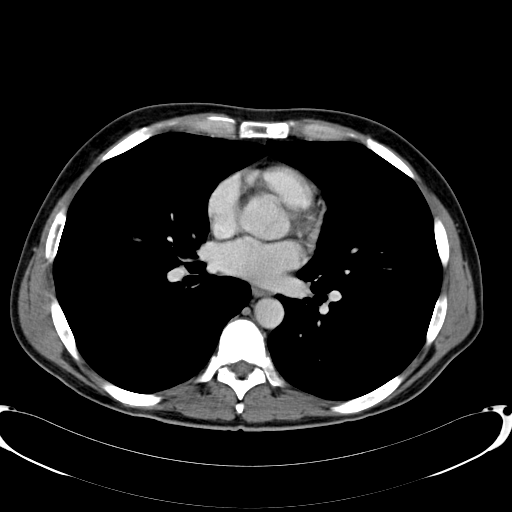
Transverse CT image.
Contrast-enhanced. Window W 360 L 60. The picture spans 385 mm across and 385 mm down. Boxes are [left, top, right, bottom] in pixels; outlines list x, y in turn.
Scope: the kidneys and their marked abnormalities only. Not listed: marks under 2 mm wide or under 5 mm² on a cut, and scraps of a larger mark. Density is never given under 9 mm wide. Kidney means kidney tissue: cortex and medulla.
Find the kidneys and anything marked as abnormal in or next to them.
This slice is roughly 14 cm above the level of the kidneys and shows no kidney.